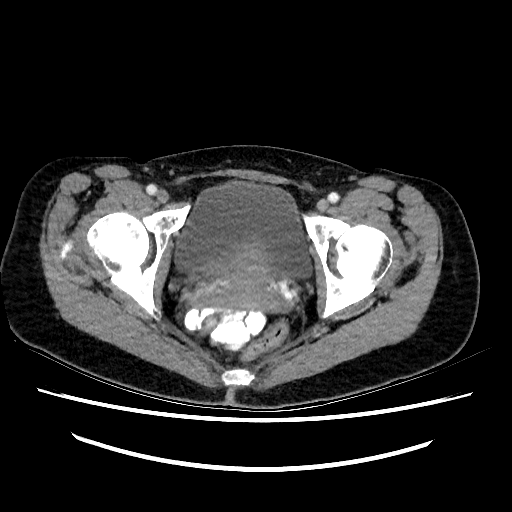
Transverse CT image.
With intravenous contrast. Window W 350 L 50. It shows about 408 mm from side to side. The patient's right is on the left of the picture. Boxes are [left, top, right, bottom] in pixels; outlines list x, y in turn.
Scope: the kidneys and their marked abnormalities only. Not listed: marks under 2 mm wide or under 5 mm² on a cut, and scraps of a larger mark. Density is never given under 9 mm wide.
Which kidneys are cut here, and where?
This slice is about 19 cm below the level of the kidneys and shows no kidney.
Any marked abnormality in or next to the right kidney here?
No.
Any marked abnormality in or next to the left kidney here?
No.